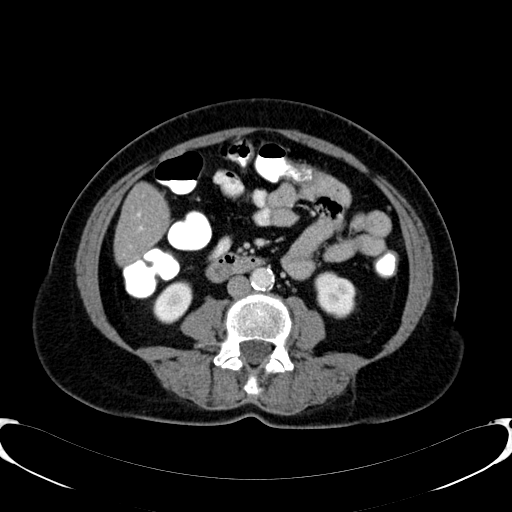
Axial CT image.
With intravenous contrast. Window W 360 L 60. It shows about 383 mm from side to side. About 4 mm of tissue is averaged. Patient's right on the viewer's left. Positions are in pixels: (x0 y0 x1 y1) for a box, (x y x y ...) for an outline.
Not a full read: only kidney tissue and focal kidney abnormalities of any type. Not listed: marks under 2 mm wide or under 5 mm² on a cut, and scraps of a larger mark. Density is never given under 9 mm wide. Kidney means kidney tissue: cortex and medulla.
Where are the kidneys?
Right kidney tissue: outline (182 281 190 285 192 290 192 302 187 311 177 321 172 323 162 322 158 319 155 314 155 302 158 296 167 287), cut through its lower pole. Left kidney tissue: outline (324 273 333 274 338 277 346 279 354 285 356 289 354 298 355 304 352 312 349 315 345 317 336 317 325 312 319 306 319 294 316 289 316 279 321 274); the slice crosses its lower pole.
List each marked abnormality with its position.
The right kidney shows no marked focal abnormality here.